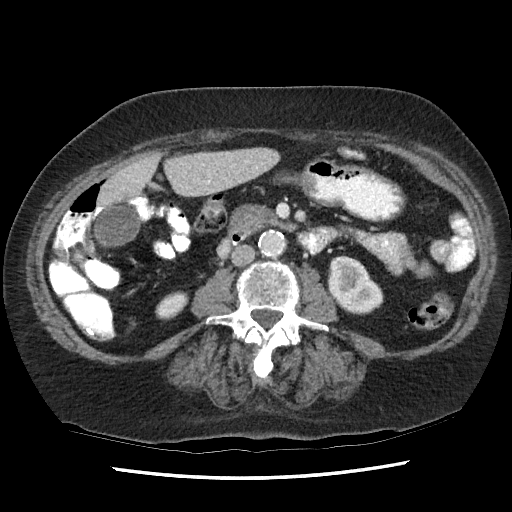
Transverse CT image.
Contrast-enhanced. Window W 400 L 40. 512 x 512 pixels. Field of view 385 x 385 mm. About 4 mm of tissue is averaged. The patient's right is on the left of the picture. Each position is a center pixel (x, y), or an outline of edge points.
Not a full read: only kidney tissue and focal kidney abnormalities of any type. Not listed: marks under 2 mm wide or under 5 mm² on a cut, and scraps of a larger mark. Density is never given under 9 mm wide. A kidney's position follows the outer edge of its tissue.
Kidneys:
Right kidney tissue: outline (173, 293) (182, 293) (184, 295) (186, 295) (188, 297) (186, 306) (174, 318) (171, 319) (159, 318) (156, 315) (157, 306) (163, 298), cut through its lower pole. Left kidney tissue: outline (336, 257) (348, 257) (357, 260) (365, 267) (372, 280) (383, 294) (382, 301) (375, 309) (368, 313) (355, 313) (341, 306) (332, 296) (329, 285) (329, 268) (332, 260); the slice crosses its lower pole.
No focal abnormality is marked in either kidney on this image.